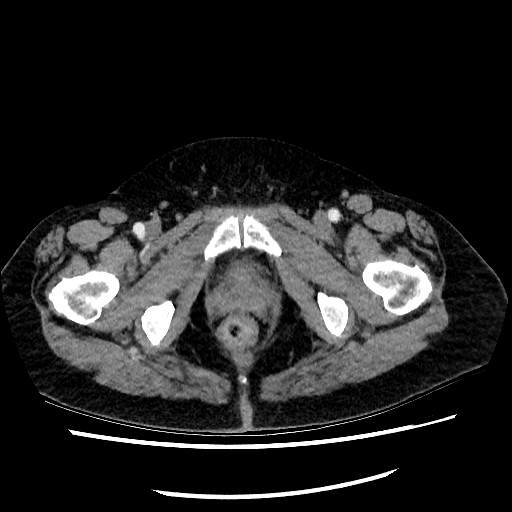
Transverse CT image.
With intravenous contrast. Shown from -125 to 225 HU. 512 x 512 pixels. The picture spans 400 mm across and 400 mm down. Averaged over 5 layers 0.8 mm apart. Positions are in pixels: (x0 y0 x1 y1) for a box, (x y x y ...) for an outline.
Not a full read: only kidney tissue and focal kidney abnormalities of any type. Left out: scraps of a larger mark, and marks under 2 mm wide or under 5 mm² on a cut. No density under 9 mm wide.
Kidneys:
This slice is roughly 17 cm below the level of the kidneys and shows no kidney.